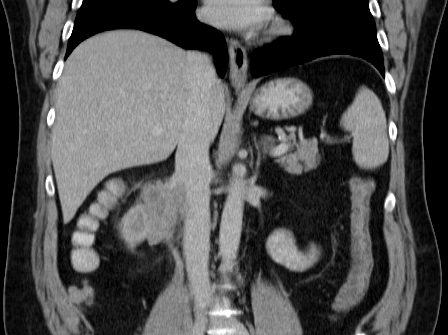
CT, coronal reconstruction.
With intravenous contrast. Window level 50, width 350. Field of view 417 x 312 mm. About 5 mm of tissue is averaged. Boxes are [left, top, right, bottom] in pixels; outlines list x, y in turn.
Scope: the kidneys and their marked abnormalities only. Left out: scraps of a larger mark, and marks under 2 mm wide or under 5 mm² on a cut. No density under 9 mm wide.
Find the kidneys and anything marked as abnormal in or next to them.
Right kidney tissue: in three parts, outline [146, 184, 151, 184, 148, 187, 151, 190, 146, 193, 146, 196, 143, 201, 144, 203, 141, 205, 148, 207, 150, 209, 147, 214, 148, 218, 147, 220, 149, 226, 145, 227, 154, 229, 154, 232, 151, 234, 152, 237, 150, 240, 148, 241, 145, 240, 133, 249, 130, 249, 123, 239, 119, 227, 125, 220, 130, 209, 139, 198, 141, 188], [172, 204, 186, 224] and [175, 190, 189, 207]. No left kidney on this image.
Focal abnormality of the right kidney, medial part, 63 x 38 mm, outline [164, 182, 179, 182, 178, 184, 182, 187, 180, 190, 181, 193, 178, 197, 177, 202, 181, 205, 185, 206, 179, 206, 177, 208, 178, 215, 174, 220, 175, 224, 172, 227, 175, 230, 170, 233, 170, 235, 168, 236, 169, 238, 163, 239, 163, 243, 161, 244, 151, 244, 149, 240, 151, 238, 151, 232, 154, 230, 152, 229, 145, 228, 149, 224, 147, 222, 147, 219, 150, 218, 147, 217, 149, 209, 141, 206, 144, 202, 143, 201, 144, 196, 146, 195, 146, 192, 151, 189, 148, 187, 153, 184, 159, 184]; mean about 65 HU, similar to the adjacent parenchyma (60 HU).